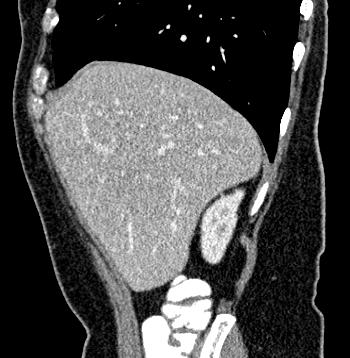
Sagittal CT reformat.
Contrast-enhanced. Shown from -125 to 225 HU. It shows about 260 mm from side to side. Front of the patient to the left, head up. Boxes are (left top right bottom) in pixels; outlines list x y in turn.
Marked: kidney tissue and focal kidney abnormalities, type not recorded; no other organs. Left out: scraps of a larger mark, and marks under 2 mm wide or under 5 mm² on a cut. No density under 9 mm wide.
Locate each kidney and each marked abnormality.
The right renal parenchyma is at (199 188 245 265).
No focal abnormality is marked in the right kidney on this image.